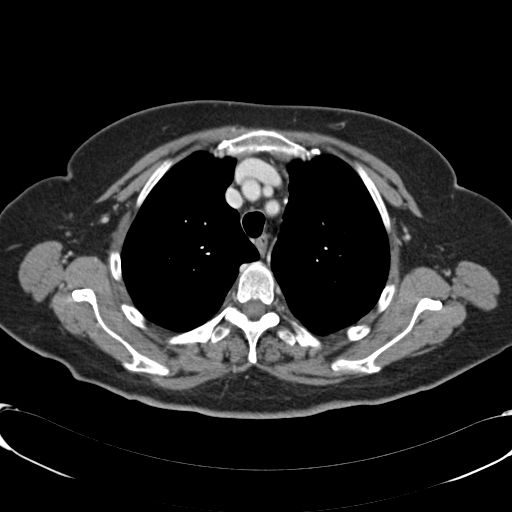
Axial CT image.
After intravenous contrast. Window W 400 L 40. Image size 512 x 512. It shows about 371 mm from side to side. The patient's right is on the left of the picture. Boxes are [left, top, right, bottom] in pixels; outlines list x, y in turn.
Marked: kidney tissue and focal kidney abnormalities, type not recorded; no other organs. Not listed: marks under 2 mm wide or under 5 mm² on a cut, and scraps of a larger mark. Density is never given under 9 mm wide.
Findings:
This slice is about 18 cm above the level of the kidneys and shows no kidney.